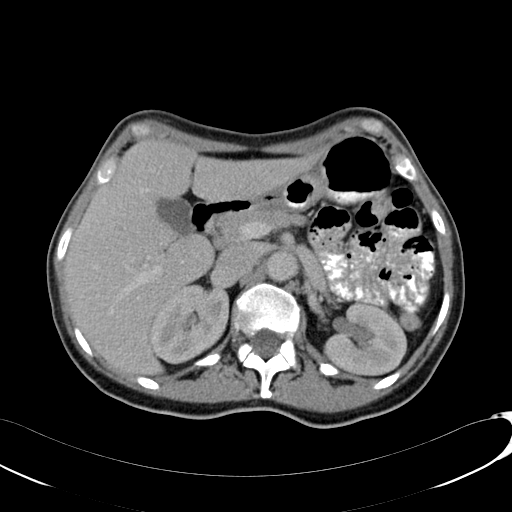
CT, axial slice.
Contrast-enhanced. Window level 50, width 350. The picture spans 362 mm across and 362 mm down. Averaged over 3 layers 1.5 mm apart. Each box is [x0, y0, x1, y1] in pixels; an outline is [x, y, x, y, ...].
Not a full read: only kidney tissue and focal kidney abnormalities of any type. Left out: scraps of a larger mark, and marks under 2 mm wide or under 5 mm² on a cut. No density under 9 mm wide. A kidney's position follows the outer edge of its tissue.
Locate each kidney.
Right kidney tissue: outline [188, 285, 202, 286, 206, 290, 211, 292, 215, 292, 218, 290, 223, 290, 224, 292, 226, 291, 229, 295, 229, 319, 223, 333, 203, 354, 184, 363, 170, 364, 159, 357, 154, 351, 152, 347, 151, 333, 155, 320, 161, 310, 173, 297, 185, 286]. Left kidney tissue: outline [354, 303, 362, 303, 368, 306, 375, 306, 377, 309, 394, 319, 405, 333, 407, 340, 407, 351, 401, 361, 392, 370, 378, 375, 364, 375, 343, 369, 334, 364, 326, 356, 324, 352, 325, 344, 331, 335, 337, 331, 345, 332, 350, 340, 356, 346, 363, 347, 367, 344, 369, 340, 368, 332, 355, 324, 347, 317, 347, 311, 350, 306], at the level of its middle third.
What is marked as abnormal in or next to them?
No focal abnormality is marked in either kidney on this image.